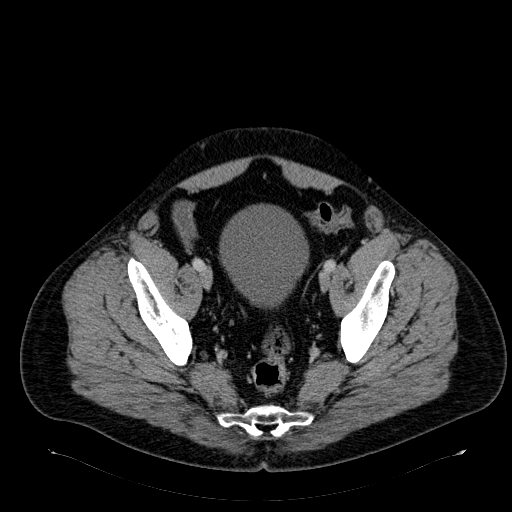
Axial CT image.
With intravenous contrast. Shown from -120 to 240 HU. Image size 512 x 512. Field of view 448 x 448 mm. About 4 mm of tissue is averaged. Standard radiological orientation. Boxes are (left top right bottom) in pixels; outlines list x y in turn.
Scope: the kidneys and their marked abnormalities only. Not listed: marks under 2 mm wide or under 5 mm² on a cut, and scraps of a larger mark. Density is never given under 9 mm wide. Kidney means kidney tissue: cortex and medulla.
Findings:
The slice lies below the level of the kidneys, by about 15 cm; no kidney tissue is cut.